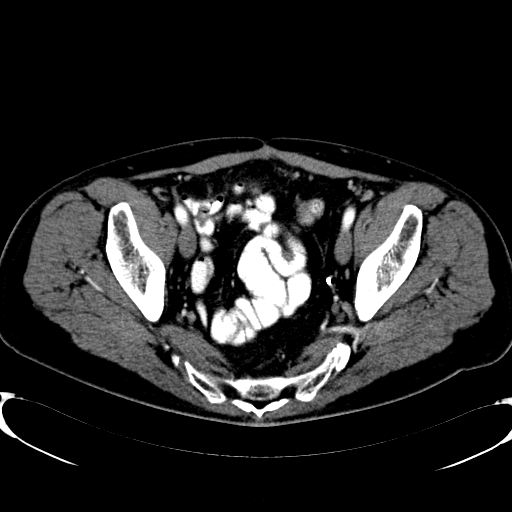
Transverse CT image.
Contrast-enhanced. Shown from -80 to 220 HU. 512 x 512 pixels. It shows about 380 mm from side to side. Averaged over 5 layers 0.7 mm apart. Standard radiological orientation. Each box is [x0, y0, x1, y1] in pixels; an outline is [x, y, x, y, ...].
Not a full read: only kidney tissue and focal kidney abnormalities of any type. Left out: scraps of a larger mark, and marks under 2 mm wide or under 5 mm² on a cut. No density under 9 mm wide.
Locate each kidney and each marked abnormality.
This slice is roughly 15 cm below the level of the kidneys and shows no kidney.